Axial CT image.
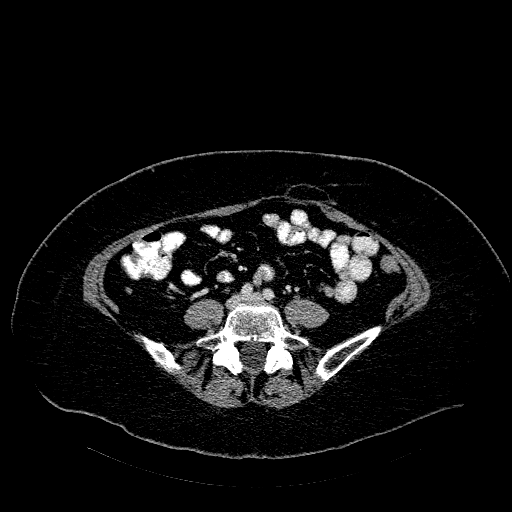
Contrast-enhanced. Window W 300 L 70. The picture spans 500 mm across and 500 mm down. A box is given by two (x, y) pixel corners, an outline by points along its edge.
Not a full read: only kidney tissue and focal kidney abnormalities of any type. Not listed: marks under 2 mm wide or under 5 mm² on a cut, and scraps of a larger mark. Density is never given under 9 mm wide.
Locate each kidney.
No kidney is on this slice, which lies about 6 cm below the level of the kidneys.
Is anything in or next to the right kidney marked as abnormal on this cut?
No.
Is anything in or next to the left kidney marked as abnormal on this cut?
No.